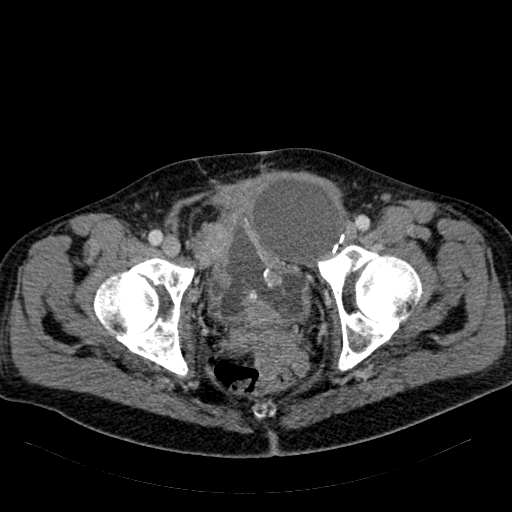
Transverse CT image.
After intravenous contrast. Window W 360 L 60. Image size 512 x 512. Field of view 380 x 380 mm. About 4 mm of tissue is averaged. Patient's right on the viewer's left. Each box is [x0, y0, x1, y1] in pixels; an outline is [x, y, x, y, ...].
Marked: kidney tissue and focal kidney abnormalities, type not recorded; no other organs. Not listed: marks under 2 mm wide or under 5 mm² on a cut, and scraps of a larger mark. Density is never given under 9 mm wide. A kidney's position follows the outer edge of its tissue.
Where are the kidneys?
This slice is roughly 16 cm below the level of the kidneys and shows no kidney.
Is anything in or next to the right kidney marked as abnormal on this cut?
No.
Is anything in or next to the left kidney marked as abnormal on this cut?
No.